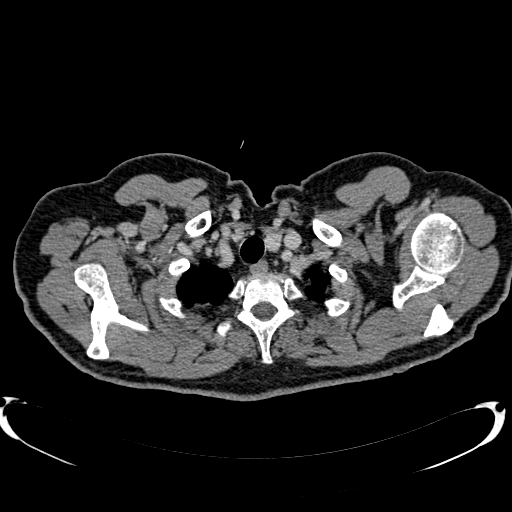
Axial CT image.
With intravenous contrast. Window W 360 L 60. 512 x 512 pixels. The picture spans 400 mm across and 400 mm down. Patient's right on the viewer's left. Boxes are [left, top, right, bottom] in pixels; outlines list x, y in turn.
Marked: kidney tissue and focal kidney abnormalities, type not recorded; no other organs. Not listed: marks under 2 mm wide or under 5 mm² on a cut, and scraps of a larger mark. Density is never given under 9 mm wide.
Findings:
This slice is about 22 cm above the level of the kidneys and shows no kidney.